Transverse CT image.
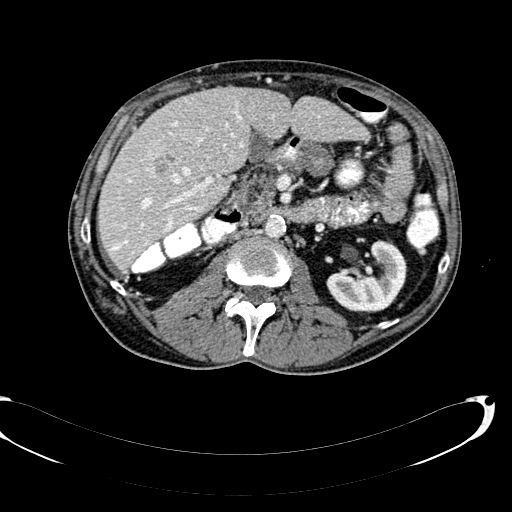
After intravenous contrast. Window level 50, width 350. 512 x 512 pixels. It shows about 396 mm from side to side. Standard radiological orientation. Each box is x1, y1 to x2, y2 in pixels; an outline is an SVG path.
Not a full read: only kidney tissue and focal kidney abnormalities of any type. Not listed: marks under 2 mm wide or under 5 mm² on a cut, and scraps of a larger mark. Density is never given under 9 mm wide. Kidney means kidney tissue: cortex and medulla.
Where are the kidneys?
The right kidney is absent. Left kidney tissue: outline M378 240H383L384 242L392 244L401 252L403 259L406 262L405 283L403 284L400 292L398 293L393 303L385 309L376 310L375 312H366L365 310H352L345 308L338 301H336L330 291L328 290V278L332 274L344 272L350 277L356 279L357 281H362L363 279L372 277L378 279L384 273V269L376 262L371 251L372 244L377 242Z; the slice crosses its mid portion.
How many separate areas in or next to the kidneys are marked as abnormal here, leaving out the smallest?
None.
The left kidney shows no marked abnormality here.